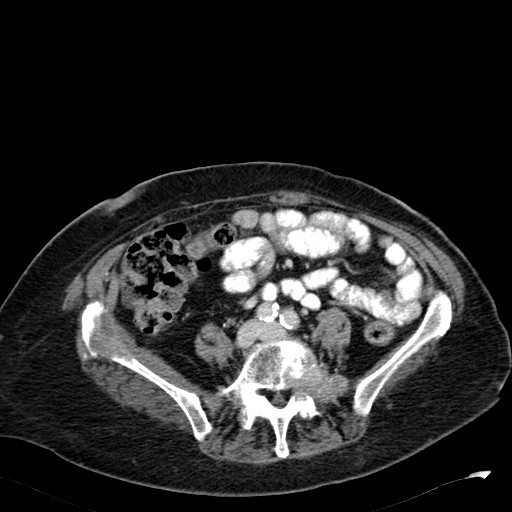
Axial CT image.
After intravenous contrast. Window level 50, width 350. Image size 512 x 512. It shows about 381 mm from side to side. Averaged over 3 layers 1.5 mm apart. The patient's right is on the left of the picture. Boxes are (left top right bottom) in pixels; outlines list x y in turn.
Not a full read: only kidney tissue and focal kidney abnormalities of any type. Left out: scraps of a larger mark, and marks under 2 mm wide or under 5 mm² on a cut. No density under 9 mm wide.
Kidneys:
No kidney is on this slice, which lies less than 3 cm below the level of the kidneys.